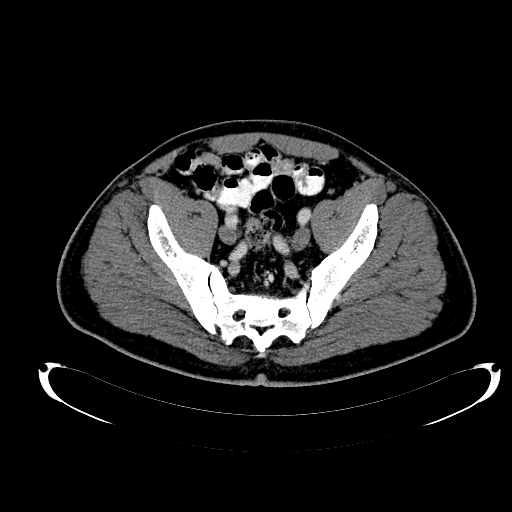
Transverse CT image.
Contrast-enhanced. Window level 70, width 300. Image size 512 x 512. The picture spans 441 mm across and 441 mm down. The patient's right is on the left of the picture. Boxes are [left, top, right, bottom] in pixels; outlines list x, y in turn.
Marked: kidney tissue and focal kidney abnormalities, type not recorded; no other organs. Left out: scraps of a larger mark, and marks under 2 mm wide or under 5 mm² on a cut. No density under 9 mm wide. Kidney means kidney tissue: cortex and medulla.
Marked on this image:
No kidney is on this slice, which lies roughly 11 cm below the level of the kidneys.